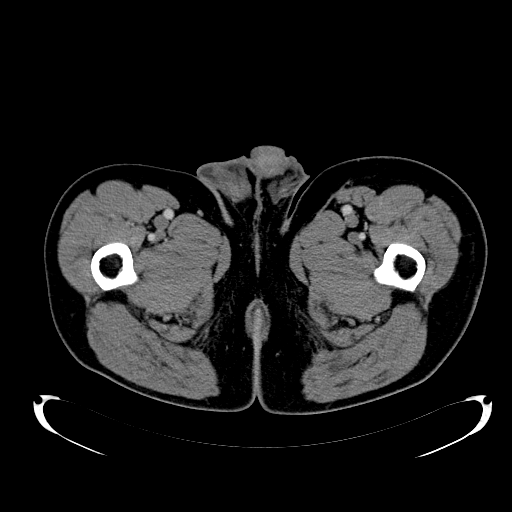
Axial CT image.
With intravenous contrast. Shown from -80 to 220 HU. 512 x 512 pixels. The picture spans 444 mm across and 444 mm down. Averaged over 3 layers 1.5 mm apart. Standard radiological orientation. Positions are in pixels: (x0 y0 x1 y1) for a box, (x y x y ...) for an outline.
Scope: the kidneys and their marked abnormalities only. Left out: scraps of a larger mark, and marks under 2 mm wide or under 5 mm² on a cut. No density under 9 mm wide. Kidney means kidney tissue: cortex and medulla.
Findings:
The slice lies below the level of the kidneys, by about 25 cm; no kidney tissue is cut.